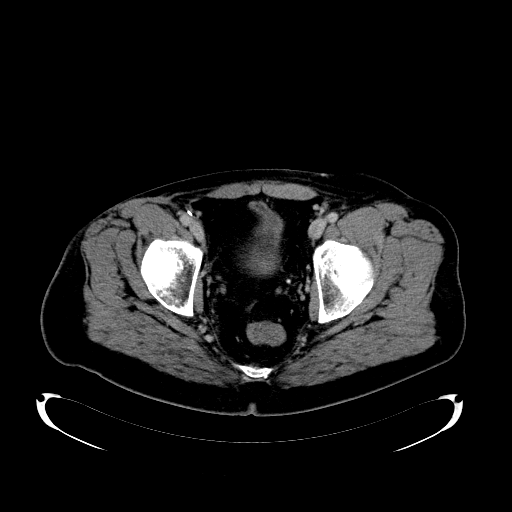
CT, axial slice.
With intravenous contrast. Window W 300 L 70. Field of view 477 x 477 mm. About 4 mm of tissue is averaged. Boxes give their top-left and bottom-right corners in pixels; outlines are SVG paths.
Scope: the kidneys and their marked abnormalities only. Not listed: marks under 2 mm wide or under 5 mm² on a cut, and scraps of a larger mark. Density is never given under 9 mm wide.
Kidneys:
The slice lies below the level of the kidneys, by roughly 18 cm; no kidney tissue is cut.